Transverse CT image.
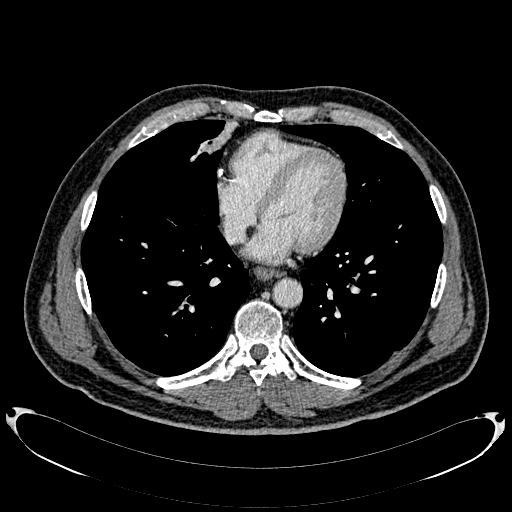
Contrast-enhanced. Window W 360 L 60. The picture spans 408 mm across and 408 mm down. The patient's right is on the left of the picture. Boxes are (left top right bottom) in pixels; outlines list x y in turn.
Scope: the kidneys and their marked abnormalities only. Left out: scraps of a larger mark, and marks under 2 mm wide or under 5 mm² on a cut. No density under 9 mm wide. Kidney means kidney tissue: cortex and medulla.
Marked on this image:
The slice lies above the level of the kidneys, by about 12 cm; no kidney tissue is cut.